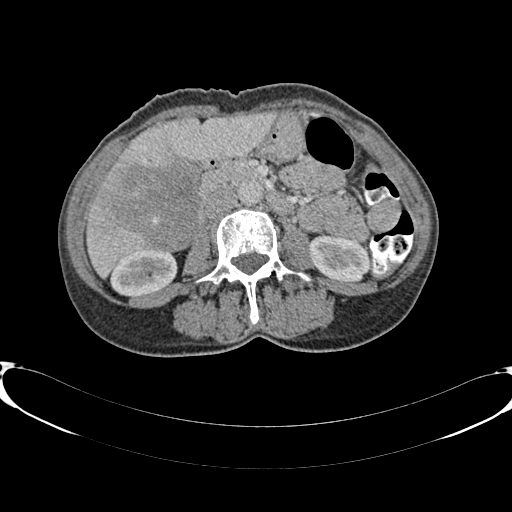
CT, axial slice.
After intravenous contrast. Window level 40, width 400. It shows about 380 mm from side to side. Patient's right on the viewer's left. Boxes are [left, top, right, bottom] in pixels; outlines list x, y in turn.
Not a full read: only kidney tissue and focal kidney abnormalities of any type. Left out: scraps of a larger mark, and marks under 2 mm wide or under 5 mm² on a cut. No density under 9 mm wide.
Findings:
Right kidney tissue: outline [138, 251, 167, 251, 174, 257, 175, 262, 177, 263, 177, 274, 175, 275, 172, 282, 162, 290, 152, 292, 151, 294, 141, 295, 137, 298, 132, 298, 131, 296, 119, 294, 110, 284, 110, 278, 112, 277, 113, 271, 115, 270, 117, 263, 123, 257]; the slice crosses its lower third. Left kidney tissue: outline [319, 236, 346, 238, 347, 240, 356, 241, 364, 248, 364, 250, 368, 253, 369, 257, 369, 271, 366, 273, 364, 278, 360, 282, 338, 282, 337, 280, 326, 278, 315, 267, 313, 261, 311, 260, 310, 248, 311, 241], cut through its lower third.
No focal abnormality is marked in either kidney on this image.